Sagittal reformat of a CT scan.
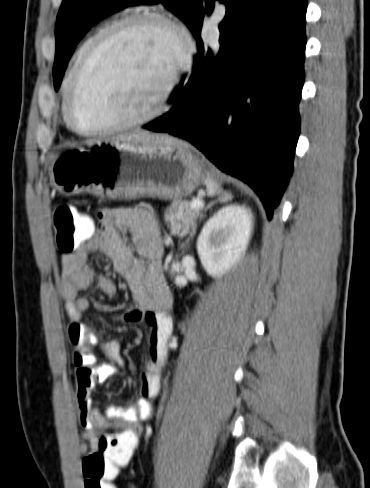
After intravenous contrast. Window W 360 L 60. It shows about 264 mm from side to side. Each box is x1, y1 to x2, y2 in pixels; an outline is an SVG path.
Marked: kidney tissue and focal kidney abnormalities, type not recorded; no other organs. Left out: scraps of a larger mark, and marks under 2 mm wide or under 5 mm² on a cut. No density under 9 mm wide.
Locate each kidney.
Left kidney x1=195 y1=203 x2=254 y2=278.
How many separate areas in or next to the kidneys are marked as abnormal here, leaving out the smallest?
None.
No focal abnormality is marked in the left kidney on this image.